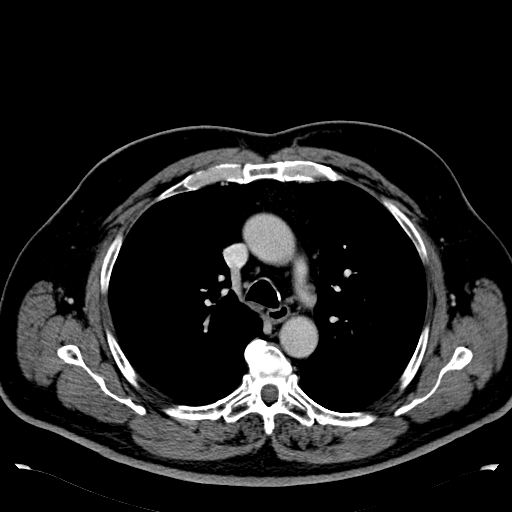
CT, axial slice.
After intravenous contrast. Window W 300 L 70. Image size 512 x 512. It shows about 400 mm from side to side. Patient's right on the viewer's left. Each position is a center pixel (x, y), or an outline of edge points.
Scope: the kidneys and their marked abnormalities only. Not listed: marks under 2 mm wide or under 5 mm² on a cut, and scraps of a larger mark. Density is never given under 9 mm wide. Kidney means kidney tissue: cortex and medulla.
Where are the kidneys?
No kidney is on this slice, which lies roughly 18 cm above the level of the kidneys.
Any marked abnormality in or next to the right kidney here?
No.
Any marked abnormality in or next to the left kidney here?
No.